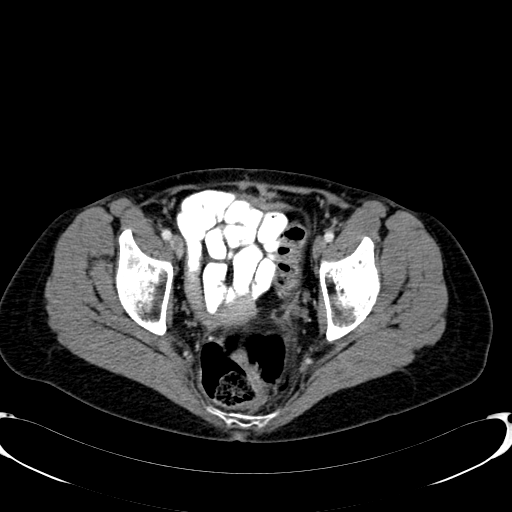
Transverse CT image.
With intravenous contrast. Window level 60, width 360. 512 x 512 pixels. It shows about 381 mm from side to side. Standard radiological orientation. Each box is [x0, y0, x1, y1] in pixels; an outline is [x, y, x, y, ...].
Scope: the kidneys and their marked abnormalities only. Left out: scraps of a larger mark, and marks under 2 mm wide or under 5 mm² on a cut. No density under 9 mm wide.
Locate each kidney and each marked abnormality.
The slice lies below the level of the kidneys, by about 15 cm; no kidney tissue is cut.